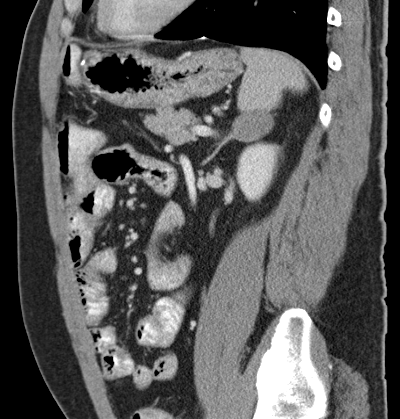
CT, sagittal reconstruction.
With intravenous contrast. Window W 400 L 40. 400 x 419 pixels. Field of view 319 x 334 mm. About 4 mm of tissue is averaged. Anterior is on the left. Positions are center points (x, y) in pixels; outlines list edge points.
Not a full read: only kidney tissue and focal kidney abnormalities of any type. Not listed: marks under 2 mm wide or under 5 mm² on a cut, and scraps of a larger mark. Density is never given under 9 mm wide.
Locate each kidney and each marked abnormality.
Left kidney tissue: outline (263, 142) (270, 143) (276, 147) (277, 158) (265, 192) (260, 197) (250, 199) (245, 196) (238, 181) (239, 160) (246, 149).
No focal abnormality is recorded in the left kidney on this cut.